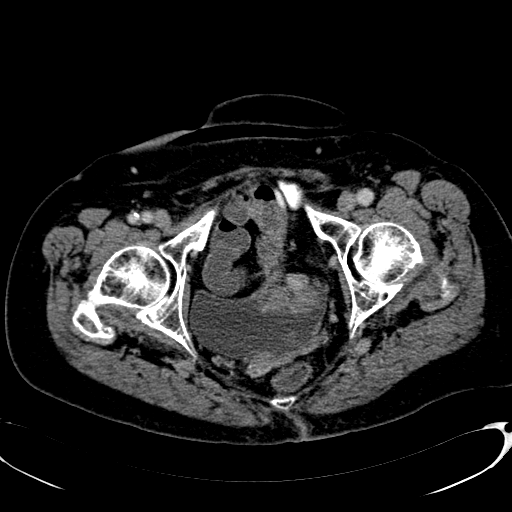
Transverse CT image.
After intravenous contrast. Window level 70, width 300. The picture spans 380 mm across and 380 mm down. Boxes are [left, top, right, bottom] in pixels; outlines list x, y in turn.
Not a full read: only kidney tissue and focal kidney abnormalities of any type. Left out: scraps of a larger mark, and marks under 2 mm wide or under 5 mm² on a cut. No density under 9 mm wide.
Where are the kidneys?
This slice is about 12 cm below the level of the kidneys and shows no kidney.
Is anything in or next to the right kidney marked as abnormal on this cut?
No.
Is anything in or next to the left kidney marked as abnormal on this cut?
No.